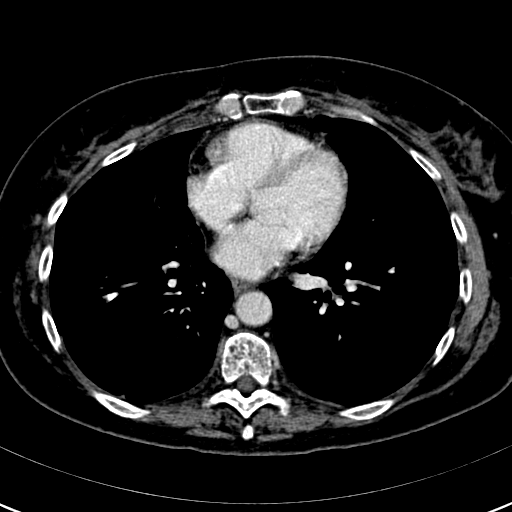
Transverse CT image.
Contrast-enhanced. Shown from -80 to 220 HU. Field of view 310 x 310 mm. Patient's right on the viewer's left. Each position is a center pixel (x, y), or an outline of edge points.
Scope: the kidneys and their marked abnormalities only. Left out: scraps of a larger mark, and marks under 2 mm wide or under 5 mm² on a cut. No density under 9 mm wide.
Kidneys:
No kidney is on this slice, which lies about 9 cm above the level of the kidneys.